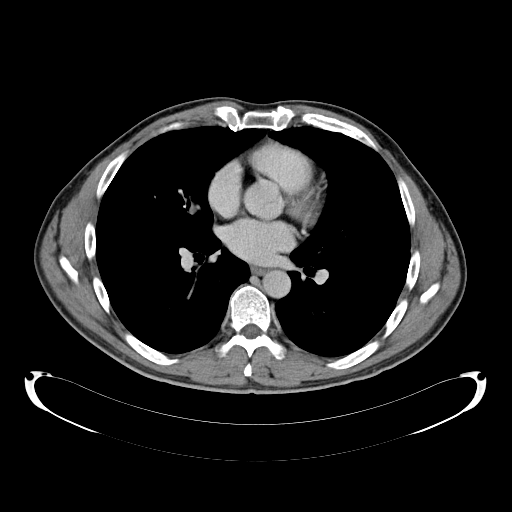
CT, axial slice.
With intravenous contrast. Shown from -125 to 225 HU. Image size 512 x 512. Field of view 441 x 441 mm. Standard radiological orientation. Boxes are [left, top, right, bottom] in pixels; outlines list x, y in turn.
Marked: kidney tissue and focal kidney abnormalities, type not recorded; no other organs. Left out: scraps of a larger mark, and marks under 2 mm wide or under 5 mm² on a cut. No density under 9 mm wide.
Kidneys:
The slice lies above the level of the kidneys, by roughly 13 cm; no kidney tissue is cut.